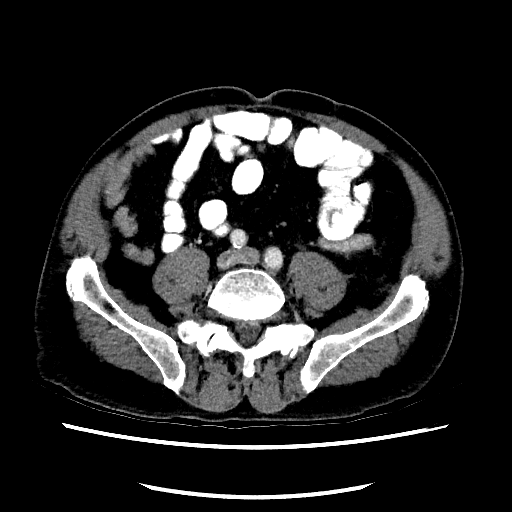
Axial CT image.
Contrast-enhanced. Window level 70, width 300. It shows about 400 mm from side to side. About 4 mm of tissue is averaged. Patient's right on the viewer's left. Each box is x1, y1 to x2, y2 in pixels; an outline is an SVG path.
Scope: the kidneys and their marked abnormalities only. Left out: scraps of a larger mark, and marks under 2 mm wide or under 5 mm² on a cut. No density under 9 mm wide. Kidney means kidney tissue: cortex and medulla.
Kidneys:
This slice is roughly 6 cm below the level of the kidneys and shows no kidney.